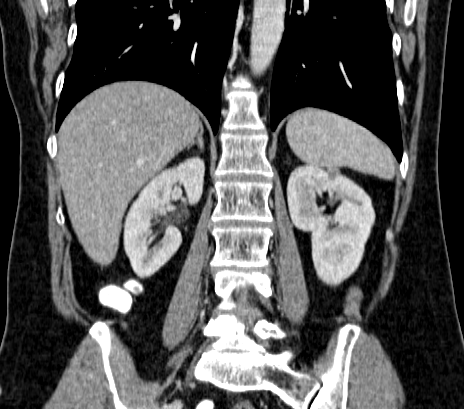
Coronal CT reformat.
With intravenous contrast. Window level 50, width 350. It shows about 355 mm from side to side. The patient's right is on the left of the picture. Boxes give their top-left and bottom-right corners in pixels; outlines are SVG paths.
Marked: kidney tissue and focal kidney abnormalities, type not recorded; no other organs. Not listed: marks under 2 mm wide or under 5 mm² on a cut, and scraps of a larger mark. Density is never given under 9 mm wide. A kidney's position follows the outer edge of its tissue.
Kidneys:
Right kidney tissue: x1=122 y1=157 x2=206 y2=280. The left renal parenchyma is at x1=285 y1=165 x2=377 y2=286.
No focal abnormality is recorded in either kidney on this cut.